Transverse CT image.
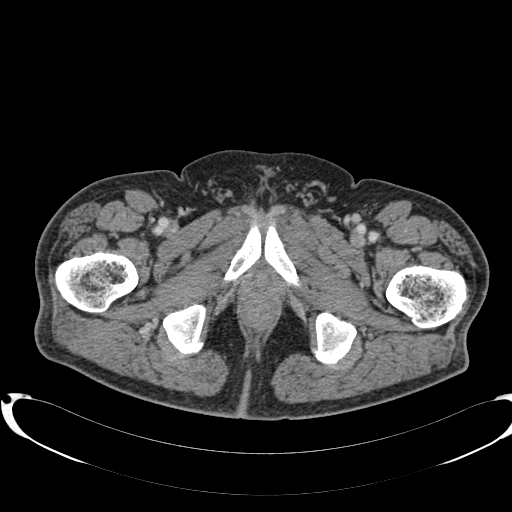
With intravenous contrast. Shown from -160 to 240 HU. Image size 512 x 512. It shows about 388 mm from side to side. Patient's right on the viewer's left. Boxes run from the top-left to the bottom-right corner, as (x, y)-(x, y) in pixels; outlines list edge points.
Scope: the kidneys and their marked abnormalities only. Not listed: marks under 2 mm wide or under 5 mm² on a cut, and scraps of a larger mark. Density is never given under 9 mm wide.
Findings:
This slice is roughly 20 cm below the level of the kidneys and shows no kidney.